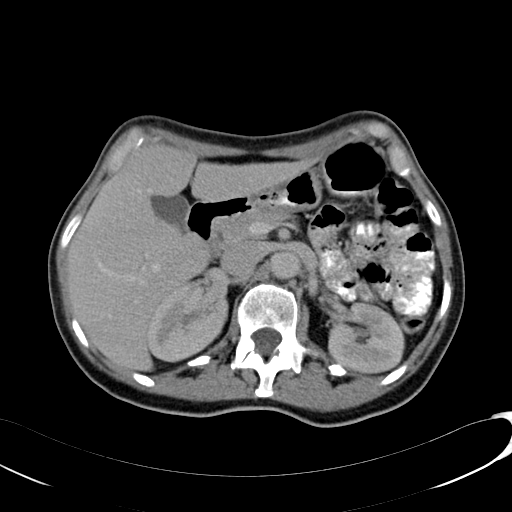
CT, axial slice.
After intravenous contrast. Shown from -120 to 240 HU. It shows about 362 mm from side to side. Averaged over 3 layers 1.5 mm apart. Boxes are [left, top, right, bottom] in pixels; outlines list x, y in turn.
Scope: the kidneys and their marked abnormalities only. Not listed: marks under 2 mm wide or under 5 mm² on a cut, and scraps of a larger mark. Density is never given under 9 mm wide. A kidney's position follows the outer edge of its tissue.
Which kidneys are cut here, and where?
Right kidney [146, 280, 230, 364], at the level of its interpolar region. Left kidney [326, 301, 405, 375], cut through its interpolar region.
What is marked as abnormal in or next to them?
No focal abnormality is recorded in either kidney on this cut.